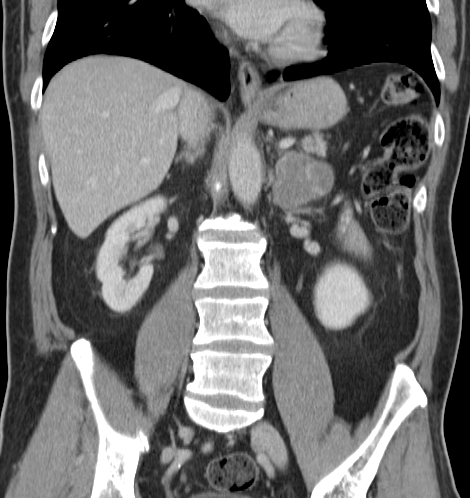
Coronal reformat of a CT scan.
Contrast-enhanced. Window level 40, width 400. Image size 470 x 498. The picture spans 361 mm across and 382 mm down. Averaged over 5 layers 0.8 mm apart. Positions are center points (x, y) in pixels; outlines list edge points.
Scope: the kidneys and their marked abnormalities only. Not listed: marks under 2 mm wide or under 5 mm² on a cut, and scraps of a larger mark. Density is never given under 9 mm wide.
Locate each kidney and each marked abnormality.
Right kidney tissue: outline (154, 197) (161, 197) (166, 200) (165, 209) (157, 217) (149, 217) (146, 220) (143, 227) (130, 239) (126, 246) (125, 255) (120, 262) (120, 264) (123, 269) (123, 277) (127, 281) (137, 274) (145, 258) (151, 258) (151, 262) (153, 265) (151, 280) (137, 303) (129, 311) (125, 313) (119, 313) (112, 310) (103, 298) (102, 284) (96, 272) (96, 260) (100, 248) (106, 238) (108, 229) (113, 222) (133, 206) (138, 205). Left kidney tissue: outline (330, 264) (348, 264) (354, 268) (364, 280) (370, 295) (370, 303) (367, 309) (359, 315) (352, 324) (341, 330) (333, 330) (323, 326) (318, 318) (314, 305) (315, 286) (324, 269).
No abnormality is recorded in either kidney on this cut.